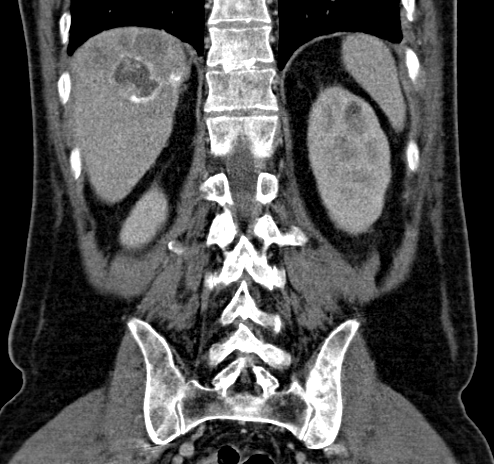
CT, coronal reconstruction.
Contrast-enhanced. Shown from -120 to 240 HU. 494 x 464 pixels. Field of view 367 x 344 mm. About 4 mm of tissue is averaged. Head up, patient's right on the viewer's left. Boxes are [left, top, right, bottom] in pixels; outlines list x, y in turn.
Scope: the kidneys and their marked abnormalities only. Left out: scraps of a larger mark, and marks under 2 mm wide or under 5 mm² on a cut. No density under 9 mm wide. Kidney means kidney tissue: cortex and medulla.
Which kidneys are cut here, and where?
Right kidney tissue: outline [155, 188, 161, 189, 168, 203, 167, 215, 162, 226, 159, 229, 156, 236, 145, 247, 132, 248, 125, 246, 121, 238, 125, 221, 142, 199, 151, 190]. Left kidney tissue: outline [334, 86, 342, 87, 368, 103, 375, 113, 381, 132, 390, 148, 391, 167, 388, 184, 384, 194, 383, 212, 382, 215, 364, 232, 348, 232, 344, 230, 339, 230, 335, 226, 325, 209, 314, 177, 314, 170, 308, 153, 307, 141, 309, 123, 311, 119, 311, 109, 316, 101, 317, 95, 322, 91].
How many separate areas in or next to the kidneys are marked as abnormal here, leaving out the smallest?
One.
- 1.4 x 1.2 cm lesion of the left kidney, lateral upper pole, at [344, 102, 362, 122]; mean about 10 HU, darker than the nearby kidney tissue (about 85 HU).
No lesion is recorded in the right kidney on this cut.